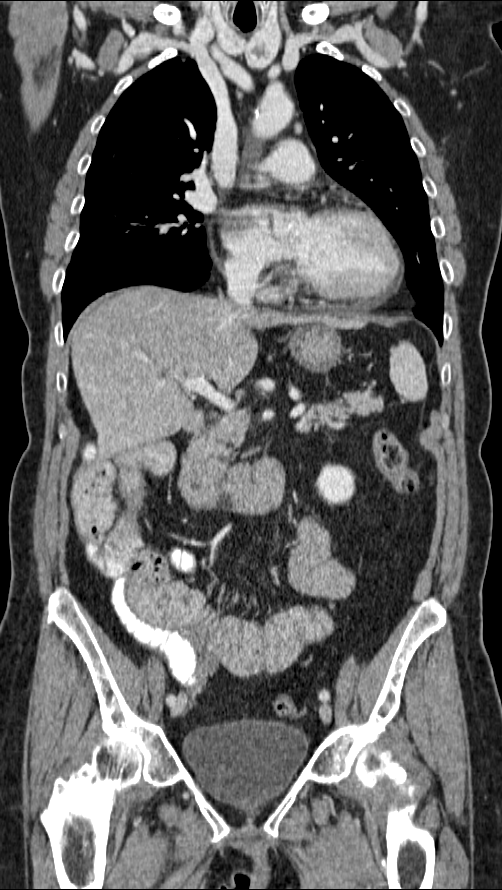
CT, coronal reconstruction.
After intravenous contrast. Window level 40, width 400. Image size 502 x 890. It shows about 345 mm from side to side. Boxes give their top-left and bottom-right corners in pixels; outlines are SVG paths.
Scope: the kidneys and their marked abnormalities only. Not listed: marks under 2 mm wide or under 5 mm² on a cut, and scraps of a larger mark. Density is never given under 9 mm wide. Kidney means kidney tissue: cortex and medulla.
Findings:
No right kidney on this image. Left kidney tissue: outline M330 465H344L348 467L351 471L354 491L350 499L345 502H337L326 495L319 487L318 480L321 473L326 467Z.
No focal abnormality is marked in the left kidney on this image.